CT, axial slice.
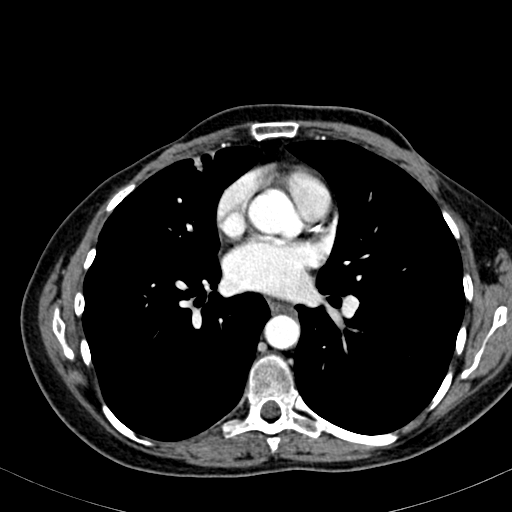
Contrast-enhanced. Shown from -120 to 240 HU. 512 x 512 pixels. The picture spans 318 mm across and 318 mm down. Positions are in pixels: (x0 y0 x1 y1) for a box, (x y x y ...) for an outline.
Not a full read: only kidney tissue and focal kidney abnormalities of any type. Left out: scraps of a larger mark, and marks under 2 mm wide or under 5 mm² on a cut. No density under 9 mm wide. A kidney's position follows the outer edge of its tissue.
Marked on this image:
No kidney is on this slice, which lies roughly 12 cm above the level of the kidneys.